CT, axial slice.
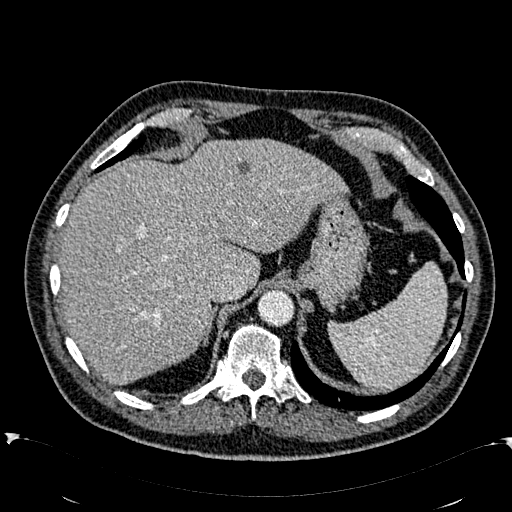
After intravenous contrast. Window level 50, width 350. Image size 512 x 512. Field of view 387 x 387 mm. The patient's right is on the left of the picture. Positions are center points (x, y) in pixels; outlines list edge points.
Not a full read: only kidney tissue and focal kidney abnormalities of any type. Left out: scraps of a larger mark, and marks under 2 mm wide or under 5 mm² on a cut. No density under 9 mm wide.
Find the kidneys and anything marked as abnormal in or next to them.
No kidney is on this slice, which lies less than 3 cm above the level of the kidneys.